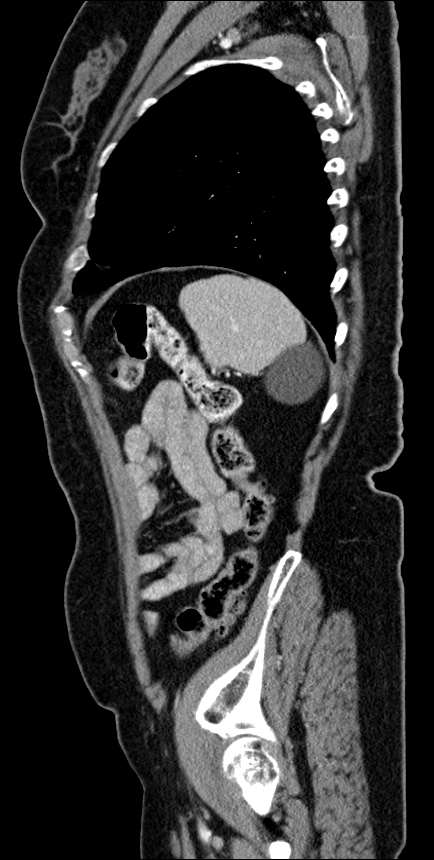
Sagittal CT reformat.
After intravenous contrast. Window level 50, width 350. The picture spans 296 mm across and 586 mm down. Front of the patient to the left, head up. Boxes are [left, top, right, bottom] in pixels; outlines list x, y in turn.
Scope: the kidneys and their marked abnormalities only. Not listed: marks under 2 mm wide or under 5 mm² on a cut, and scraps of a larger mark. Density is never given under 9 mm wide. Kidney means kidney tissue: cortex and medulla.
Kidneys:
On the left, this cut meets only the abnormality; it joins the kidney tissue on other slices.
4.3 x 3.4 cm abnormality of the left kidney, outline [304, 344, 311, 346, 318, 352, 323, 367, 323, 377, 320, 386, 305, 403, 288, 404, 274, 398, 270, 394, 266, 387, 265, 377, 270, 368, 282, 353]; about 5 HU inside, close to water in density.